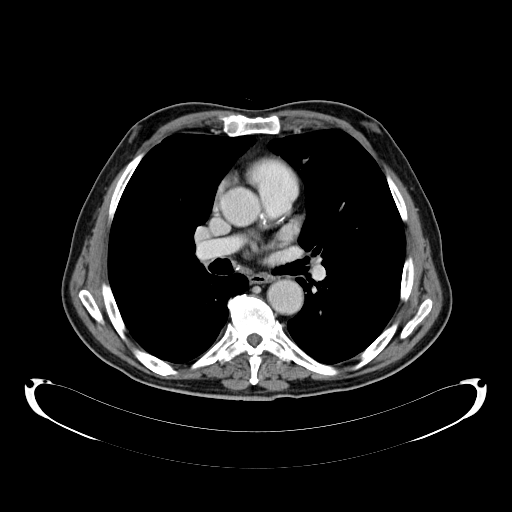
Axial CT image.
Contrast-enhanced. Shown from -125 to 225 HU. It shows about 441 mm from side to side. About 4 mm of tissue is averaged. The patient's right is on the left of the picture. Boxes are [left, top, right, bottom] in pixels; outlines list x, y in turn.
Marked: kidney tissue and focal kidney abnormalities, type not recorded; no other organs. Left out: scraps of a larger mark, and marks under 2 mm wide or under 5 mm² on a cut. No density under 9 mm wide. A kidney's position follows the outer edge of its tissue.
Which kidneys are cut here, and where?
The slice lies above the level of the kidneys, by roughly 13 cm; no kidney tissue is cut.
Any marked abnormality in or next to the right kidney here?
No.
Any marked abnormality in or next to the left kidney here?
No.